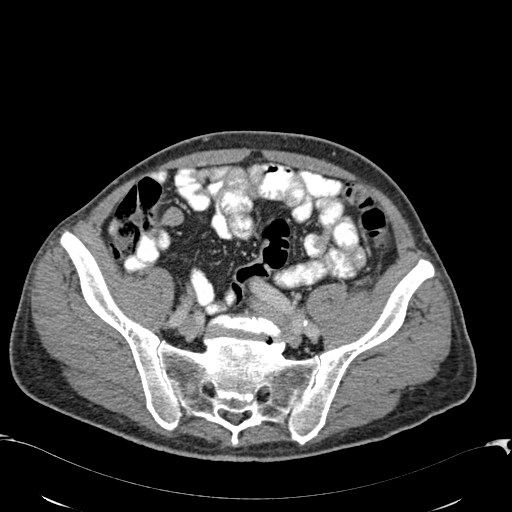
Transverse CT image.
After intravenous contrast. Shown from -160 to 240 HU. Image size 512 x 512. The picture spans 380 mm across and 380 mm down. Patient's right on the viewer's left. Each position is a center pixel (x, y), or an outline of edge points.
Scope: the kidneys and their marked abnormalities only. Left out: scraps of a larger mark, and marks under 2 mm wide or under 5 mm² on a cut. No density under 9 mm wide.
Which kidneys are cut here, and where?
The slice lies below the level of the kidneys, by less than 3 cm; no kidney tissue is cut.
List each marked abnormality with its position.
None.